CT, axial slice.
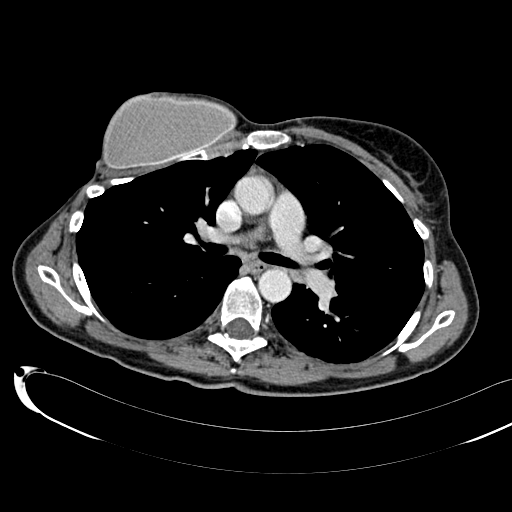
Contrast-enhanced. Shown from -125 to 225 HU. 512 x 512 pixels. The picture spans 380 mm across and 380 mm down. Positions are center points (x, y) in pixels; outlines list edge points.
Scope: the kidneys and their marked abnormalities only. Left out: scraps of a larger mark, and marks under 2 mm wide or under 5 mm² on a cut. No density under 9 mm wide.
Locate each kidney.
The slice lies above the level of the kidneys, by roughly 13 cm; no kidney tissue is cut.
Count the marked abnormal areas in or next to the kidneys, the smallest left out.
None.